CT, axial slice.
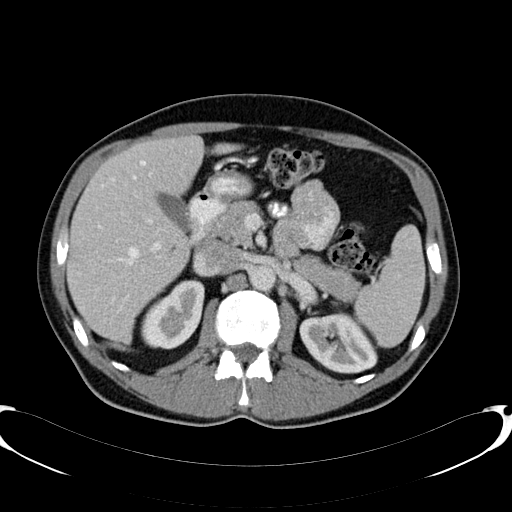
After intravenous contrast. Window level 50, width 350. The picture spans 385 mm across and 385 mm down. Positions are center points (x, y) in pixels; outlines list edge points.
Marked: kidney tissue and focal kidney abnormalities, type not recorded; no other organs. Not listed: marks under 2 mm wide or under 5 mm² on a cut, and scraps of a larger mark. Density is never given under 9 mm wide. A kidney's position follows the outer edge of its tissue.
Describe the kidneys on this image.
Right kidney tissue: outline (193, 280) (203, 284) (205, 287) (205, 296) (203, 301) (201, 319) (194, 334) (193, 333) (187, 341) (177, 348) (150, 348) (152, 346) (147, 345) (144, 342) (142, 336) (142, 323) (147, 310) (153, 304) (170, 295) (174, 287) (180, 282); the slice crosses its upper third. Left kidney tissue: outline (336, 314) (346, 315) (355, 320) (359, 324) (375, 349) (377, 358) (377, 363) (375, 366) (359, 373) (341, 373) (328, 369) (316, 360) (310, 351) (309, 352) (300, 335) (300, 326) (302, 323) (310, 318) (328, 317).
No focal abnormality is recorded in either kidney on this cut.